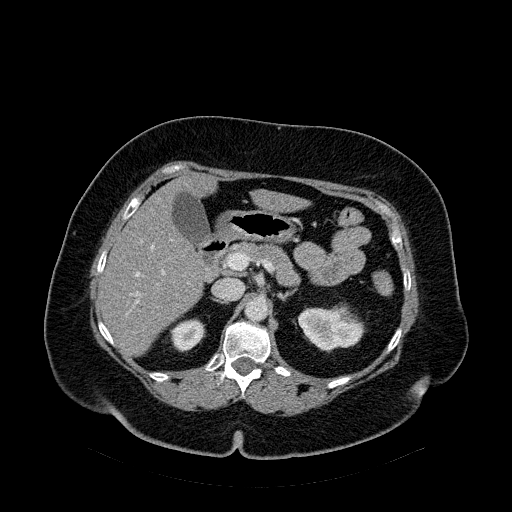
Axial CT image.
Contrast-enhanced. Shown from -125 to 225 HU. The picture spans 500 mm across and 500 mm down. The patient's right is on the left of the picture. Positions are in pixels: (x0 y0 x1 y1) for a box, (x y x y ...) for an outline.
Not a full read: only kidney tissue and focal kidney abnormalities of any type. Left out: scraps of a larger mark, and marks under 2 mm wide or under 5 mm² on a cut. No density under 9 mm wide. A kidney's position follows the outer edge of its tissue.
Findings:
Right kidney (171 320 205 352), at the level of its upper third. The left renal parenchyma is at (296 307 365 352); the slice crosses its upper third.
No abnormality is recorded in either kidney on this cut.